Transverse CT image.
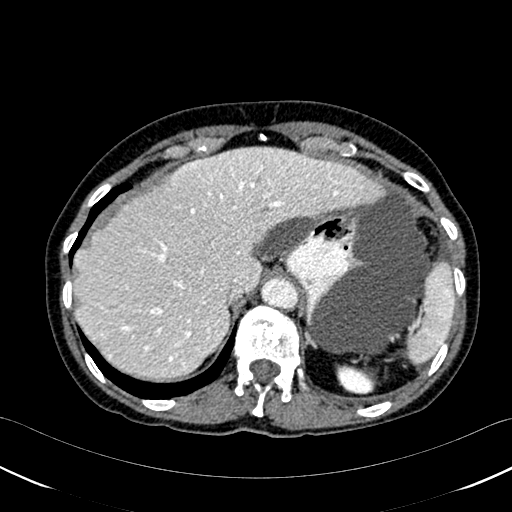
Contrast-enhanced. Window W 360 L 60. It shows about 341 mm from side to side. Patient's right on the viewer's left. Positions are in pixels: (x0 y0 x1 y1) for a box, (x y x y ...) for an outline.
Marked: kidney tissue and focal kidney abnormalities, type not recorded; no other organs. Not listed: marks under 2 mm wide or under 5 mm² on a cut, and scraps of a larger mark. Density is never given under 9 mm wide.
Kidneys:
No right kidney on this image. Left kidney tissue: (334 364 374 395), cut through its upper third.
No focal abnormality is recorded in the left kidney on this cut.